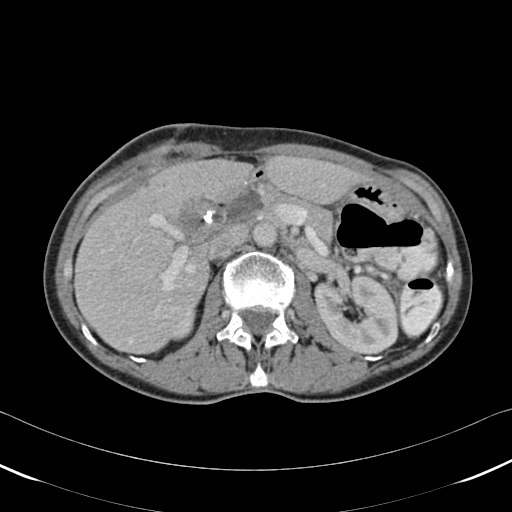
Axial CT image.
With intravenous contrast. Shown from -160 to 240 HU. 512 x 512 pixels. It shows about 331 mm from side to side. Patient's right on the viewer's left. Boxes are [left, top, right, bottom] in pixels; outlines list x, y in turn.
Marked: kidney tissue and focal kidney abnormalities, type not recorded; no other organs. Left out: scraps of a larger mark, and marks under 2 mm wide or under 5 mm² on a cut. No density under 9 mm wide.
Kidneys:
Right kidney [168, 307, 197, 342]; the slice crosses its upper pole. Left kidney [313, 274, 398, 356].
No abnormality is recorded in either kidney on this cut.